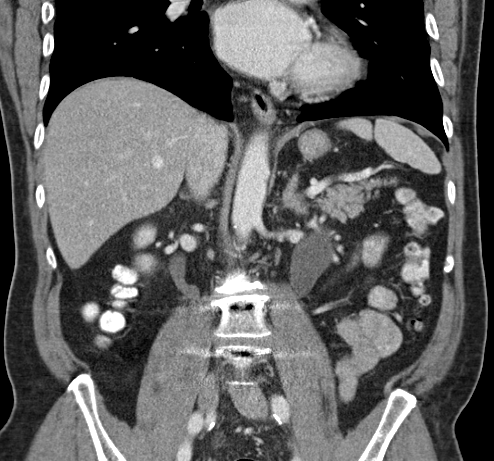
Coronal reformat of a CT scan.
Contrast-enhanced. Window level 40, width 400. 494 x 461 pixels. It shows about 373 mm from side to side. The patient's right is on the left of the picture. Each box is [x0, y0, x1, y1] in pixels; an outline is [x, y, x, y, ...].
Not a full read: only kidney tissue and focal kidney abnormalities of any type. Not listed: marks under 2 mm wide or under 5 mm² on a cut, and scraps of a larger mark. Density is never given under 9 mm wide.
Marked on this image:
Right kidney tissue: in two parts, outline [145, 226, 152, 226, 156, 230, 156, 236, 150, 243, 141, 248, 138, 248, 134, 245, 135, 236] and outline [141, 256, 149, 256, 156, 264, 153, 267, 153, 269, 149, 271, 146, 275, 141, 275, 138, 270, 135, 268, 135, 263, 137, 261, 137, 258]. The left kidney is not seen on this cut.
No focal abnormality is recorded in the right kidney on this cut.